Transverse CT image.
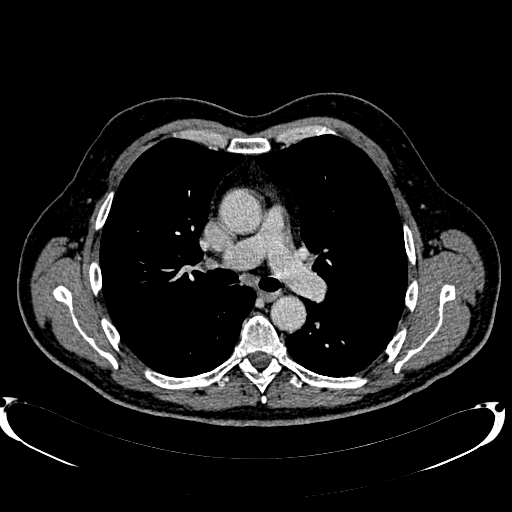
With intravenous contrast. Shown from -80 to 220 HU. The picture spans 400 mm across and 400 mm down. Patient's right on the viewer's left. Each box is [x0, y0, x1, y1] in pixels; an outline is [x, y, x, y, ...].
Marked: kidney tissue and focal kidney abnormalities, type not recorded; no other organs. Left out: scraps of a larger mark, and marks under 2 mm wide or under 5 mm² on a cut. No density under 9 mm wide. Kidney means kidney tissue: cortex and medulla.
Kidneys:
This slice is roughly 14 cm above the level of the kidneys and shows no kidney.